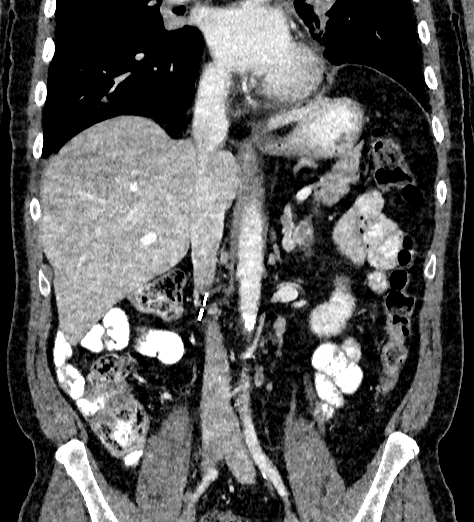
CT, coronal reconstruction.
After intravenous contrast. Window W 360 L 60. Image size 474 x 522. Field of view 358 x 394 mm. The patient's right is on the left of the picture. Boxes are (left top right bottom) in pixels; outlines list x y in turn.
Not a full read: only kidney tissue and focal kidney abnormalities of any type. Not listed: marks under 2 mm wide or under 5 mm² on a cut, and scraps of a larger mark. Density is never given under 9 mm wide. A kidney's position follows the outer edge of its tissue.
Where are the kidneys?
No right kidney on this image. Left kidney tissue: outline (338 282 344 282 348 291 352 295 354 300 352 314 349 317 347 323 344 325 338 334 331 337 317 337 312 332 309 326 309 316 312 311 320 304 327 303 329 301 336 290).
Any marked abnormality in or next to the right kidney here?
No.
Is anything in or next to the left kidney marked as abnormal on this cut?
No. No focal abnormality is marked in the left kidney on this image.